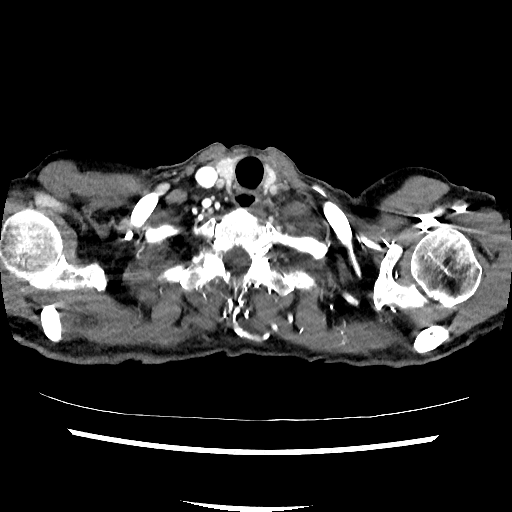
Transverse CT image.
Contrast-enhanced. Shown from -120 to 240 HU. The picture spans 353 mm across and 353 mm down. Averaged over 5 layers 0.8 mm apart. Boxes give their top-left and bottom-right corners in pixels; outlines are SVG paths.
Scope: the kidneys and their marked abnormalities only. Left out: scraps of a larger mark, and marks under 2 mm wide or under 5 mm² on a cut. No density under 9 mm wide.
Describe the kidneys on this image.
The slice lies above the level of the kidneys, by roughly 24 cm; no kidney tissue is cut.